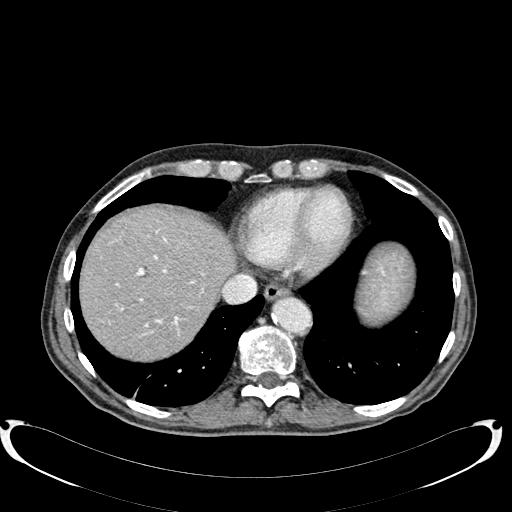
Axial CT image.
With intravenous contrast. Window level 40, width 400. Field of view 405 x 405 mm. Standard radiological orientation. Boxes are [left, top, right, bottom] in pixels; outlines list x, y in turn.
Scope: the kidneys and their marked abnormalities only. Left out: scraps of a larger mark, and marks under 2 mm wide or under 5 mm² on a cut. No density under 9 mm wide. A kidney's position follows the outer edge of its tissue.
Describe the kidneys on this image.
The slice lies above the level of the kidney, by about 8 cm; no kidney tissue is cut.